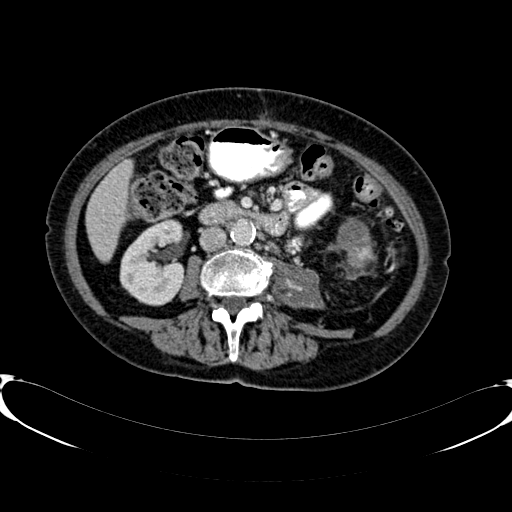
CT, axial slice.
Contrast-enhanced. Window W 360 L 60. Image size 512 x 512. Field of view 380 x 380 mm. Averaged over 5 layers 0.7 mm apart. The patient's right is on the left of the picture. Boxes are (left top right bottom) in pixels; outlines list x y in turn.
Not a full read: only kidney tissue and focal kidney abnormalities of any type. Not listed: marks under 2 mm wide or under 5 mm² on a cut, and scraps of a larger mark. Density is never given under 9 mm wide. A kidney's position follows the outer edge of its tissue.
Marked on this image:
The right renal parenchyma is at (118 219 185 308); the slice crosses its mid portion. The left kidney is absent.